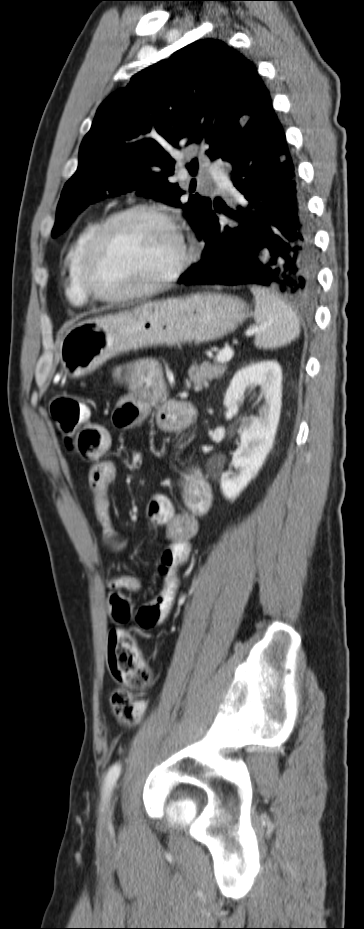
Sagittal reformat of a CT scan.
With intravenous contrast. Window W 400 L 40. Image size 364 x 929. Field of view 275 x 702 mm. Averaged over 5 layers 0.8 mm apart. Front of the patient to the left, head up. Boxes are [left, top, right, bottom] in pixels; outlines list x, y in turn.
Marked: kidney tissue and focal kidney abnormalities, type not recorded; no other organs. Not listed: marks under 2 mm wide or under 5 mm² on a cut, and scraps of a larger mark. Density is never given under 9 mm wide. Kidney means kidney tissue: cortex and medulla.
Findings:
Left kidney [219, 358, 284, 502].
Abnormality of the left kidney, at [241, 417, 252, 430]; seen only at its margin on this cut.